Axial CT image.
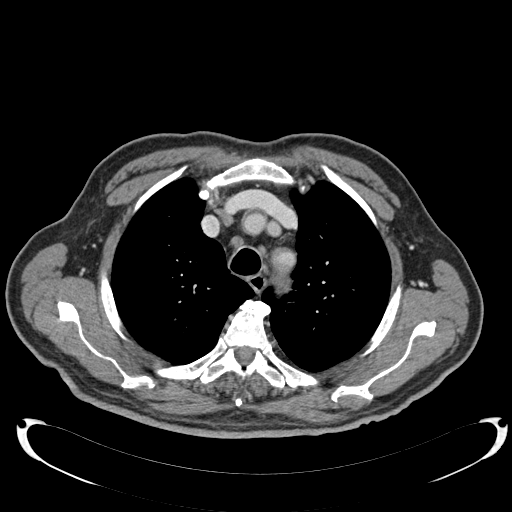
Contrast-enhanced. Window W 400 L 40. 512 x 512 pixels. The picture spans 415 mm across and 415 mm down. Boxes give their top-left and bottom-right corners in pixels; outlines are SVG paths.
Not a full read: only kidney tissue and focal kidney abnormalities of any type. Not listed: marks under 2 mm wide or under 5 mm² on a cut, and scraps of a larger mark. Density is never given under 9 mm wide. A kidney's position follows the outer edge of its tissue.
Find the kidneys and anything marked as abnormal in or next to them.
This slice is about 25 cm above the level of the kidneys and shows no kidney.